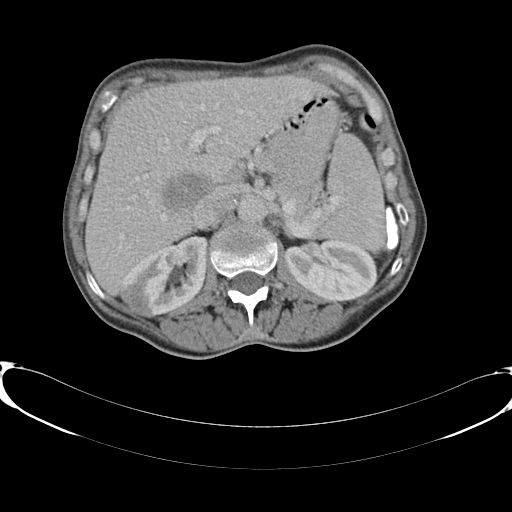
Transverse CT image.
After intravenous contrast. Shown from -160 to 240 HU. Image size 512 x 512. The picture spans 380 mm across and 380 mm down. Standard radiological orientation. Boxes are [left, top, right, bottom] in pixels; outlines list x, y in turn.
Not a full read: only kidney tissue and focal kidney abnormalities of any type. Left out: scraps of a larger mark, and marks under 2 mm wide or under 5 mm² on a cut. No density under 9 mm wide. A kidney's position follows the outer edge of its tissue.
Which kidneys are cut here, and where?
Right kidney tissue: outline [195, 236, 206, 238, 206, 274, 205, 279, 203, 280, 201, 290, 189, 303, 187, 303, 181, 309, 169, 311, 167, 314, 155, 315, 154, 317, 151, 317, 152, 311, 148, 295, 144, 286, 137, 286, 122, 292, 125, 276, 131, 270, 131, 268, 134, 267, 143, 257, 149, 255, 151, 252, 154, 252, 156, 249, 177, 245, 184, 241, 186, 238]. Left kidney tissue: outline [323, 242, 337, 242, 349, 244, 362, 249, 372, 257, 376, 264, 377, 278, 375, 286, 368, 294, 361, 298, 354, 299, 351, 301, 331, 302, 314, 295, 296, 280, 286, 260, 286, 250, 290, 247, 295, 246, 303, 247, 307, 249, 315, 257, 320, 259, 322, 250, 321, 245].
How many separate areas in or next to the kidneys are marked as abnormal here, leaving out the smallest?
One.
Focal abnormality of the right kidney, posterolateral part, 28 x 20 mm, at [119, 285, 153, 318]; average density 55 HU, darker than the nearby kidney tissue (about 125 HU).
No focal abnormality is marked in the left kidney on this image.